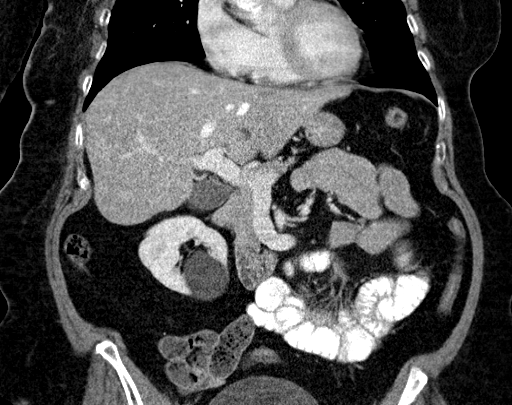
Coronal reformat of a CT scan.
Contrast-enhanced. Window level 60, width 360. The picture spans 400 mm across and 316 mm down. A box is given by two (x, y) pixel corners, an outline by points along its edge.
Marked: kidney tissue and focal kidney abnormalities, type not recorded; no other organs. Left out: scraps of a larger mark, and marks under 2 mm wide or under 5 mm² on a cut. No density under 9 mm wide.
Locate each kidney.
Right kidney tissue: outline (180, 216) (189, 216) (202, 221) (224, 240) (228, 249) (227, 261) (229, 271) (226, 272) (224, 267) (219, 262) (207, 254) (208, 250) (205, 243) (203, 241) (198, 241) (196, 237) (182, 242) (178, 246) (175, 255) (175, 259) (178, 264) (178, 269) (184, 272) (185, 281) (191, 294) (190, 295) (177, 292) (158, 281) (143, 264) (139, 253) (141, 244) (146, 234) (152, 228) (166, 220) (174, 219). No left kidney on this image.
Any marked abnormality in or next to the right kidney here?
Yes. Focal lesion of the right kidney, medial part, 3.7 x 3.3 cm, outline (199, 252) (207, 253) (219, 261) (225, 267) (227, 273) (224, 289) (218, 296) (214, 298) (204, 299) (194, 297) (191, 295) (186, 286) (183, 271) (184, 263) (188, 258); attenuation near 5 HU, near water density.
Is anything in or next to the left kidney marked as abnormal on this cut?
No.